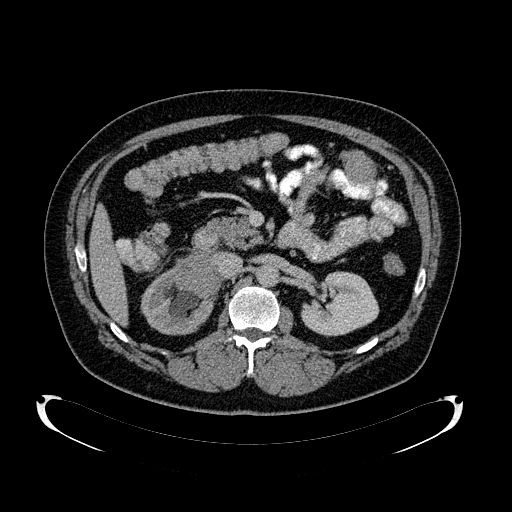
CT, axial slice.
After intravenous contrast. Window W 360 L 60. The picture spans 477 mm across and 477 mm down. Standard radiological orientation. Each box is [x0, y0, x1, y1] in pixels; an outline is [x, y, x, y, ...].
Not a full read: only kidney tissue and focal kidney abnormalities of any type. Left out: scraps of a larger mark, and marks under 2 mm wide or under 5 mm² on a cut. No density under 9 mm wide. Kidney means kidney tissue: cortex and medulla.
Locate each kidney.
Right kidney tissue: outline [179, 258, 181, 259, 177, 266, 177, 268, 180, 269, 180, 286, 173, 287, 169, 291, 171, 294, 170, 310, 175, 315, 183, 317, 190, 314, 205, 300, 203, 295, 211, 295, 213, 292, 216, 293, 213, 297, 213, 309, 203, 324, 194, 331, 189, 333, 171, 334, 155, 328, 150, 321, 148, 324, 147, 316, 143, 307, 141, 309, 141, 301, 143, 300, 143, 296, 151, 282, 171, 269]; the slice crosses its interpolar region. The left renal parenchyma is at [299, 270, 381, 337], at the level of its interpolar region.
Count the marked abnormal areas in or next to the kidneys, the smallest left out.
One.
The right kidney has an abnormality of 48 x 36 mm, anteromedial part, outline [190, 254, 202, 255, 208, 258, 211, 265, 216, 271, 215, 273, 219, 276, 217, 279, 219, 282, 222, 284, 218, 291, 214, 292, 212, 295, 200, 295, 193, 291, 185, 290, 180, 286, 179, 283, 184, 282, 179, 281, 181, 281, 182, 280, 180, 277, 180, 270, 177, 269, 177, 265, 179, 261, 185, 258, 179, 256, 185, 256]; average density 65 HU, similar to the adjacent parenchyma (55 HU).
No abnormality is recorded in the left kidney on this cut.